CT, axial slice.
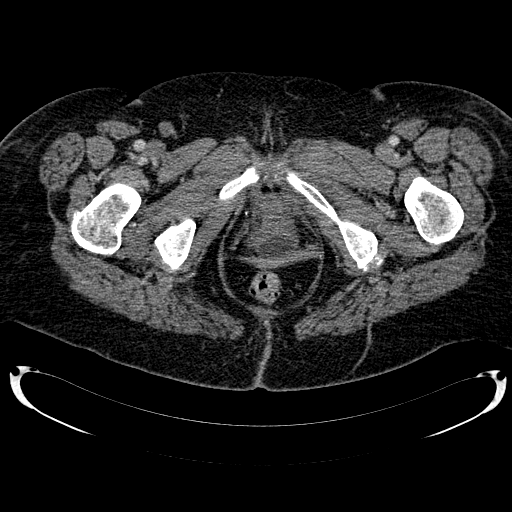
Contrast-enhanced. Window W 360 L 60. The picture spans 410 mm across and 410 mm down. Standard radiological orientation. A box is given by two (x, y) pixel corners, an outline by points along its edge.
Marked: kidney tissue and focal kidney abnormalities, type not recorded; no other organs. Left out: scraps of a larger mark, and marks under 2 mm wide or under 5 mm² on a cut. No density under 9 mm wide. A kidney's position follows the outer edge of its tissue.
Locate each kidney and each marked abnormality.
The slice lies below the level of the kidney, by about 19 cm; no kidney tissue is cut.